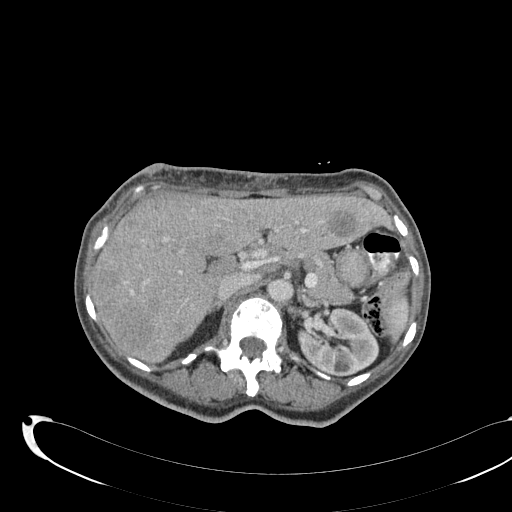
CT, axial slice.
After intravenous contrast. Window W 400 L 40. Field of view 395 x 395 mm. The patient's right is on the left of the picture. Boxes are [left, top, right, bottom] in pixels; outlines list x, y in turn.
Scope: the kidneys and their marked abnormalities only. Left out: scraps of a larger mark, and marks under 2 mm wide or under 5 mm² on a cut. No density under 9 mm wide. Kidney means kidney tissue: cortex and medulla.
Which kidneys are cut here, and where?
The right kidney ends at about this level. Left kidney tissue: [297, 307, 380, 378]; the slice crosses its middle third.
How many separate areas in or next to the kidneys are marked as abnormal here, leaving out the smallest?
One.
- Focal lesion of the left kidney, posterior part, 12 by 10 mm, at [333, 358, 351, 373]; mean about 5 HU, close to water in density, darker than the nearby kidney tissue (about 105 HU).